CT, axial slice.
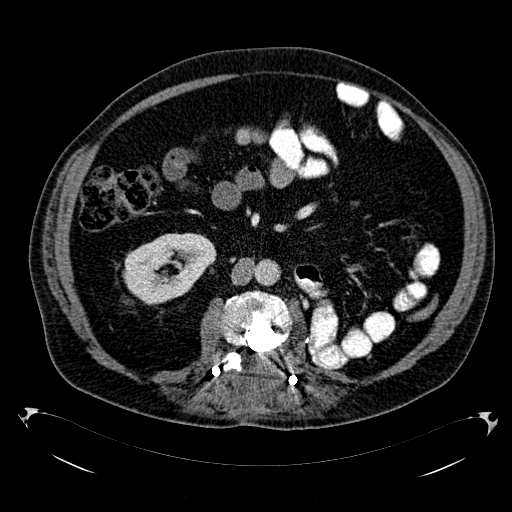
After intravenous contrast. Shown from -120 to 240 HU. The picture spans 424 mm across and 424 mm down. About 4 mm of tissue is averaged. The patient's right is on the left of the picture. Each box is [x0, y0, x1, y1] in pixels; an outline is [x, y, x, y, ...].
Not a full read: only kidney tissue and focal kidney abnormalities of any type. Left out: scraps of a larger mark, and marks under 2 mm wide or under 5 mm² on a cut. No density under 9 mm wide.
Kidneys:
Right kidney tissue: [123, 231, 218, 306]. There is no left kidney.
No focal lesion is recorded in the right kidney on this cut.